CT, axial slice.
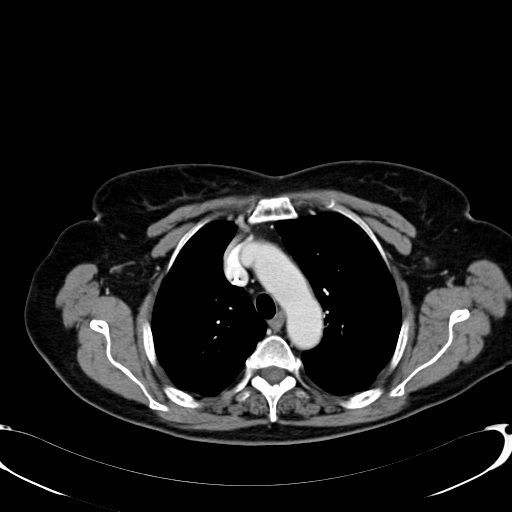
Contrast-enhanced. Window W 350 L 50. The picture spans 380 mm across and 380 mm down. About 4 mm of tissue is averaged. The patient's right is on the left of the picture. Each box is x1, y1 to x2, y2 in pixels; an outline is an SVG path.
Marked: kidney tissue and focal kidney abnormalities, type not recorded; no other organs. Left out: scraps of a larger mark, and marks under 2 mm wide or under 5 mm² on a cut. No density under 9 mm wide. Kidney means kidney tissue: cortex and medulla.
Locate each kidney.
This slice is roughly 19 cm above the level of the kidneys and shows no kidney.
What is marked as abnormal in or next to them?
None.